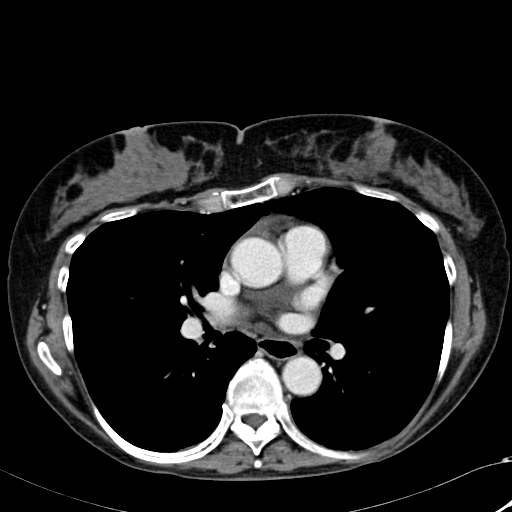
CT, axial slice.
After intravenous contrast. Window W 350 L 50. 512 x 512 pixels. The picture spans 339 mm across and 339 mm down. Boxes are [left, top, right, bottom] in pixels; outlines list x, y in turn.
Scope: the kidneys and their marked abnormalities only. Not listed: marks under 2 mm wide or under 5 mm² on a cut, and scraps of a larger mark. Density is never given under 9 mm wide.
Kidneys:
This slice is about 13 cm above the level of the kidney and shows no kidney.